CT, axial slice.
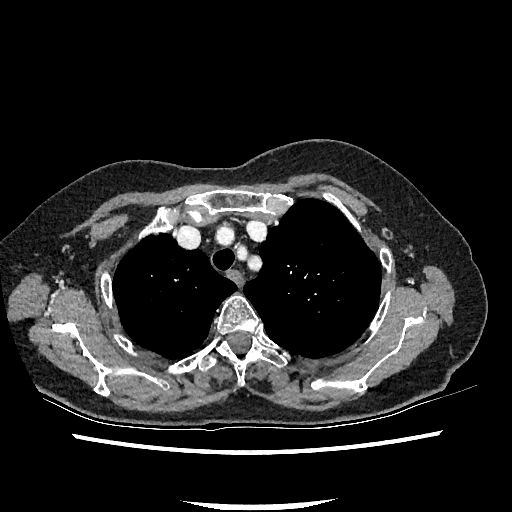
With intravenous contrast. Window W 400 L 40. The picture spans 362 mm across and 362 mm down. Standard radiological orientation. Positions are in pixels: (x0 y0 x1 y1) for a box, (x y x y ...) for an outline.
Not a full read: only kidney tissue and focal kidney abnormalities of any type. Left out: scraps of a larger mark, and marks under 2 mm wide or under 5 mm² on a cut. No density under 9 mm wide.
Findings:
This slice is roughly 22 cm above the level of the kidneys and shows no kidney.